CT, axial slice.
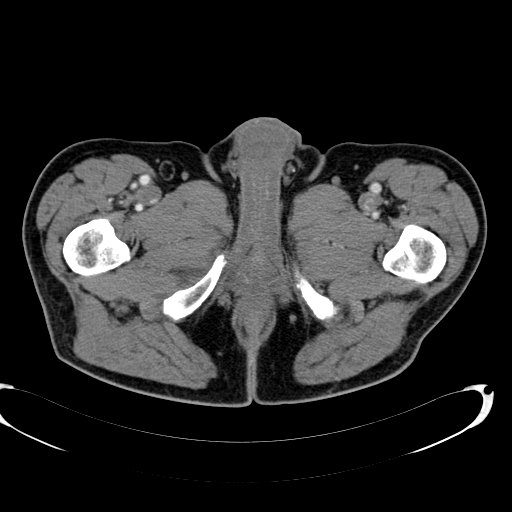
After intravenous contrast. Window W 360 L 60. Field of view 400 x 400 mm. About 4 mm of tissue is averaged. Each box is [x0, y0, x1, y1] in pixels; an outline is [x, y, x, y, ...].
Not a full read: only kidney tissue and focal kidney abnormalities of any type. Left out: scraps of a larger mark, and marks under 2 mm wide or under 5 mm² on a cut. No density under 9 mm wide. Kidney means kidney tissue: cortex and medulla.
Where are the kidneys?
This slice is roughly 23 cm below the level of the kidney and shows no kidney.
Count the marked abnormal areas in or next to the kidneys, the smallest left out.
None.